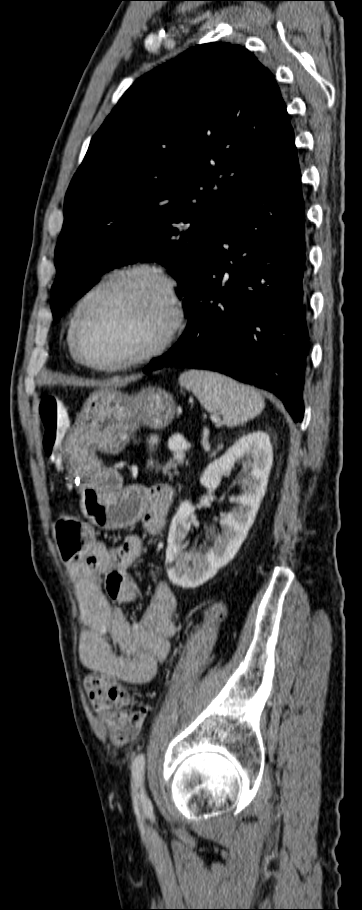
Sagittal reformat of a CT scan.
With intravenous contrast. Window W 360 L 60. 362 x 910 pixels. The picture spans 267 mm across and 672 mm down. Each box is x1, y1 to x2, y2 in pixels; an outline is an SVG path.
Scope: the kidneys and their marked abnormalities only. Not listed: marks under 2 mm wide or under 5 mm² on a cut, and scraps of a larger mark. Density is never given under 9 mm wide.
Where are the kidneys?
The left renal parenchyma is at x1=163 y1=429 x2=274 y2=591.
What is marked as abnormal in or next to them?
The left kidney has a focal abnormality of 9 x 6 mm, anterior lower third, at x1=163 y1=562 x2=177 y2=572.